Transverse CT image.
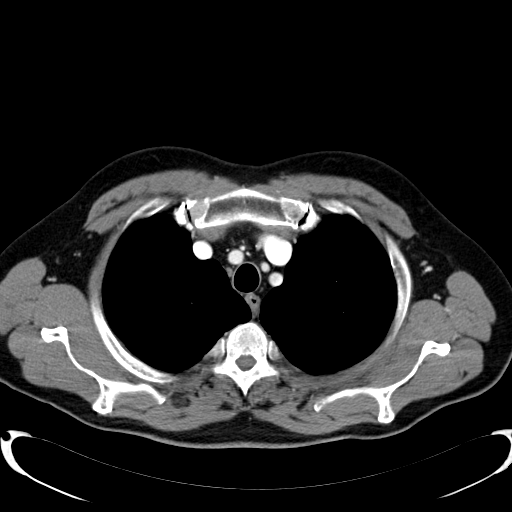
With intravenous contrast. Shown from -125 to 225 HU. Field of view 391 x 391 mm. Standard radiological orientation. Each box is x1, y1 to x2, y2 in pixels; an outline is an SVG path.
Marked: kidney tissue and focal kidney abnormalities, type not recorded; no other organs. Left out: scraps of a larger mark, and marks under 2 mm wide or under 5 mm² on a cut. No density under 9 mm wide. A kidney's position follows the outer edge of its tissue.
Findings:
The slice lies above the level of the kidney, by about 27 cm; no kidney tissue is cut.